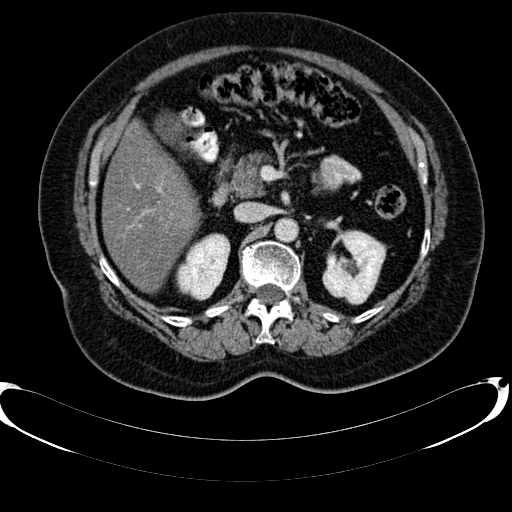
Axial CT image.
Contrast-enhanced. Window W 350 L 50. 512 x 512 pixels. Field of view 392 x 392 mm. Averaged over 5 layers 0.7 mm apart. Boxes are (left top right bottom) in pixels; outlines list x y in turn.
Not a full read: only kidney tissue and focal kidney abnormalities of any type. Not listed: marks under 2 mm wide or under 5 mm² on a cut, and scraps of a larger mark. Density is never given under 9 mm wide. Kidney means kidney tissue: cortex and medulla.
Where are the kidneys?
Right kidney tissue: (175 233 232 302), cut through its upper pole. The left renal parenchyma is at (322 229 387 306), at the level of its interpolar region.
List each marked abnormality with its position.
No focal abnormality is marked in either kidney on this image.